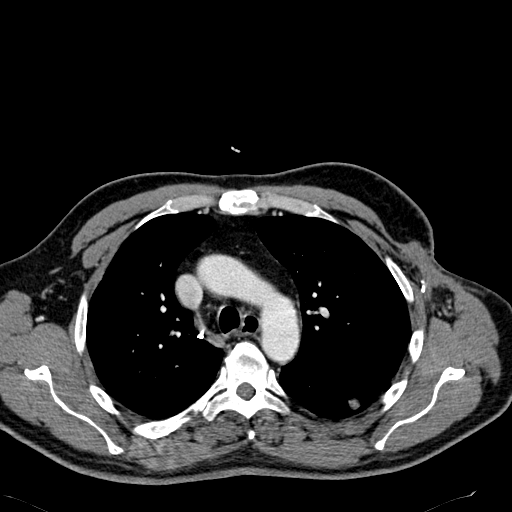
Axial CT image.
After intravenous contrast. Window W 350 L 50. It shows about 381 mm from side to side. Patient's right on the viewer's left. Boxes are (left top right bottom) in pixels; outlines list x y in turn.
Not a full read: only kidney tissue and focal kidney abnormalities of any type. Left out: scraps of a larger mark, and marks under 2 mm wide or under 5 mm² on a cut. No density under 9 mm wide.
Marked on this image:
This slice is about 18 cm above the level of the kidneys and shows no kidney.